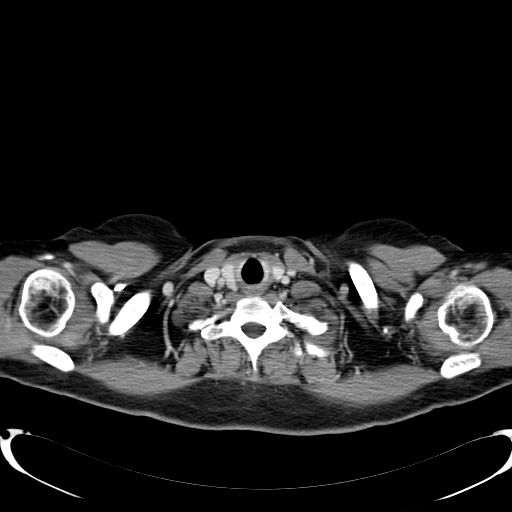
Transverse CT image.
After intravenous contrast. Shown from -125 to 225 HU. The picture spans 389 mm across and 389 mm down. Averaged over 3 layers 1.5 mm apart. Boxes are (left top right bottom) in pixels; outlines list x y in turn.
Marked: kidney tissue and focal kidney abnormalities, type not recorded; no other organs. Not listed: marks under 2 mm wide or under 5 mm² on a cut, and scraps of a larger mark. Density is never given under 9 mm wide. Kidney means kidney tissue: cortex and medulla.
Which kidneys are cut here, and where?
The slice lies above the level of the kidneys, by roughly 26 cm; no kidney tissue is cut.
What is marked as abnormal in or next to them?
None.